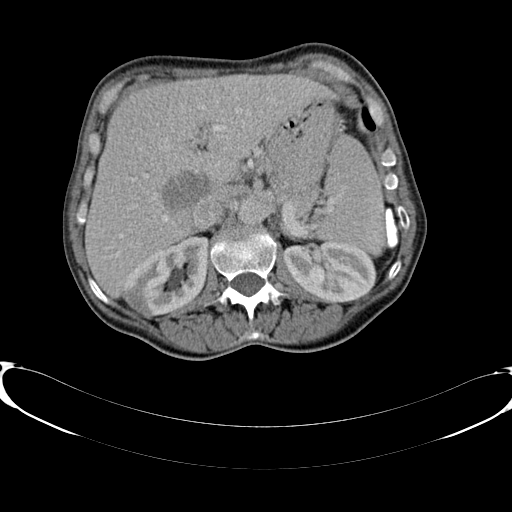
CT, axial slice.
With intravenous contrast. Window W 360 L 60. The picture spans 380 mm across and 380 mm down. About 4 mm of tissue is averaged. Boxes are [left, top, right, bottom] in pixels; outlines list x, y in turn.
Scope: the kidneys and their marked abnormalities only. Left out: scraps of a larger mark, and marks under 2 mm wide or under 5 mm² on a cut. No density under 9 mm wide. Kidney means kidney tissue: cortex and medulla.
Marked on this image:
Right kidney tissue: outline [190, 237, 205, 237, 208, 241, 207, 274, 205, 284, 194, 300, 181, 310, 152, 317, 153, 314, 147, 303, 145, 296, 142, 293, 143, 288, 140, 286, 132, 290, 124, 291, 125, 283, 132, 271, 149, 256, 157, 251, 179, 244]. Left kidney tissue: outline [325, 243, 344, 244, 348, 245, 349, 247, 356, 248, 373, 261, 373, 264, 375, 265, 376, 280, 372, 290, 369, 292, 368, 295, 363, 296, 358, 300, 354, 300, 353, 302, 323, 302, 316, 296, 311, 295, 308, 291, 306, 291, 296, 282, 294, 276, 291, 274, 290, 269, 288, 268, 288, 264, 286, 264, 286, 261, 284, 259, 284, 251, 286, 248, 293, 247, 296, 245, 307, 246, 310, 248, 317, 261, 320, 263, 322, 261, 320, 247, 322, 244].
The right kidney has a focal lesion of 2.7 x 1.7 cm, posterolateral part, outline [141, 286, 143, 287, 142, 292, 145, 295, 147, 302, 153, 314, 151, 317, 145, 316, 131, 308, 123, 300, 123, 293, 124, 292]; attenuation near 60 HU, hypodense to the adjacent parenchyma (120 HU).
The left kidney shows no marked focal lesion here.